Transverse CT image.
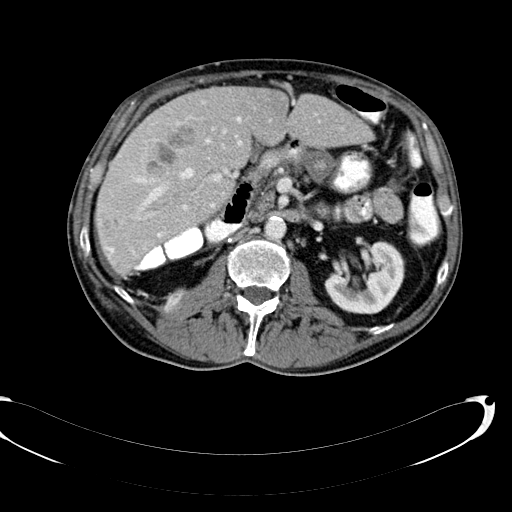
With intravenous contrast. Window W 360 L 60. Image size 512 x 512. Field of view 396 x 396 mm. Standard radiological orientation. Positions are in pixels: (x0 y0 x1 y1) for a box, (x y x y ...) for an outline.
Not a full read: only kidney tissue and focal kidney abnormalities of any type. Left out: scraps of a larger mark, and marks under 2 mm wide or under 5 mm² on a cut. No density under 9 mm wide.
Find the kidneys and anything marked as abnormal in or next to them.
There is no right kidney. Left kidney tissue: outline (376 242 387 242 401 253 403 260 403 281 400 290 397 292 393 300 383 310 381 310 378 313 348 312 347 310 340 308 338 305 334 303 334 301 328 295 325 283 332 274 340 274 342 277 349 279 349 285 353 287 355 290 365 290 367 286 367 279 370 277 371 274 378 272 380 270 374 264 374 258 372 257 370 250 372 244), cut through its middle third.
No focal abnormality is marked in the left kidney on this image.